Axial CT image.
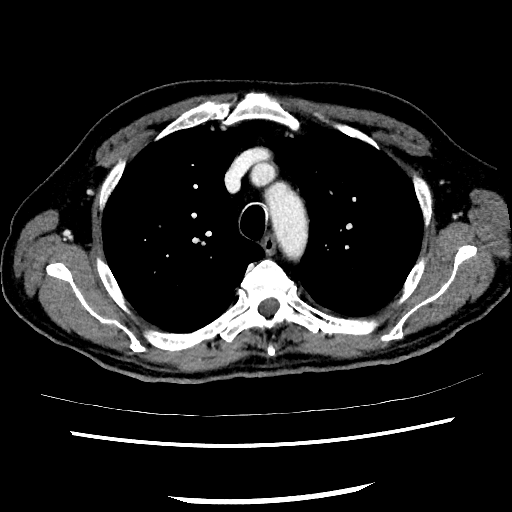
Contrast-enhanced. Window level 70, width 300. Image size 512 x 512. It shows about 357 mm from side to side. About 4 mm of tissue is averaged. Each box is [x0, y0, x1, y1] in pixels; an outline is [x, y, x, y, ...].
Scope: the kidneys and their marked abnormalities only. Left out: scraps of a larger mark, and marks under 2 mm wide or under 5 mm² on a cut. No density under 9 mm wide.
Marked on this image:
This slice is roughly 19 cm above the level of the kidneys and shows no kidney.